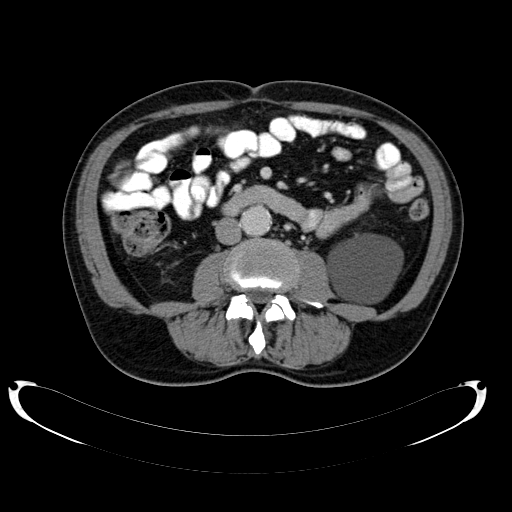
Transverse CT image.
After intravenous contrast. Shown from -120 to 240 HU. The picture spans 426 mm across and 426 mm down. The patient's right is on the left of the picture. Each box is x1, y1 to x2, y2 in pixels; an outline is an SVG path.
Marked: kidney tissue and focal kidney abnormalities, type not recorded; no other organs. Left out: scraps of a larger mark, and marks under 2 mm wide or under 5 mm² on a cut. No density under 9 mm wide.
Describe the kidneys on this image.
The right kidney ends at about this level. No left kidney tissue is outlined on this cut, only the lesion.
The left kidney has a lesion of 66 x 60 mm, outline M361 232H370L389 237L400 245L404 253L403 267L392 291L383 300L373 305H358L345 301L333 289L326 270V261L331 249L338 242L351 238L354 235Z; average density 5 HU, close to water in density.